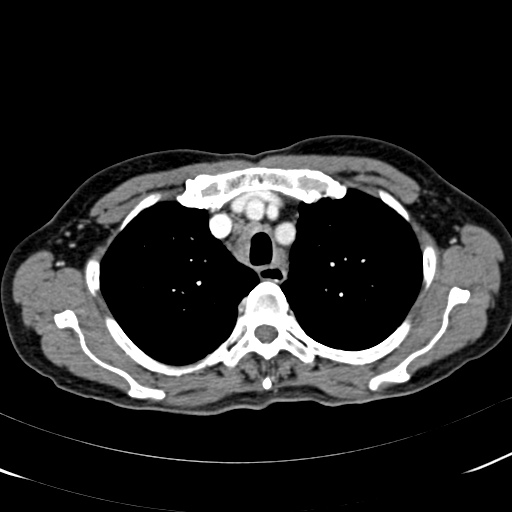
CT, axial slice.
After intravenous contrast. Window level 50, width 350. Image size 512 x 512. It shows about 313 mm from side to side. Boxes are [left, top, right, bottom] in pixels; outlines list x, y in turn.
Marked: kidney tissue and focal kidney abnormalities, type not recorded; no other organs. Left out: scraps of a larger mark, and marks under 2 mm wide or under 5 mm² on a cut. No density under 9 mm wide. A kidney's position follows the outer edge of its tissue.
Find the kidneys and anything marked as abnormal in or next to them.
The slice lies above the level of the kidneys, by roughly 18 cm; no kidney tissue is cut.